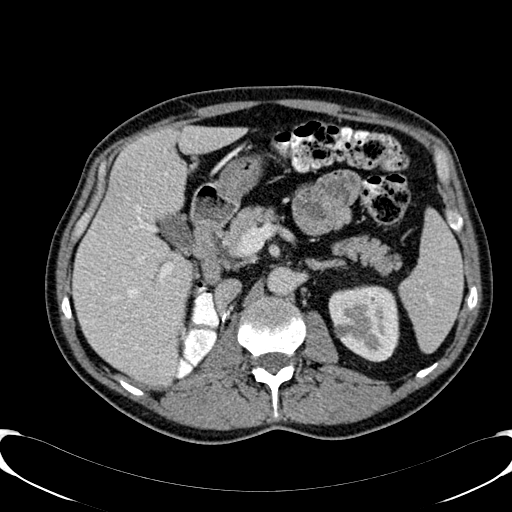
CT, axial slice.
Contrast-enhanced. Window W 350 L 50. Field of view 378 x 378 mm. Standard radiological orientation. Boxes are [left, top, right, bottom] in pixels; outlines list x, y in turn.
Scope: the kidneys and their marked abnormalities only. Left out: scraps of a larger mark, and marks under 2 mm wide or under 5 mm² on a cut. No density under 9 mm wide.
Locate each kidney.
The right kidney is not seen on this cut. Left kidney tissue: outline [361, 288, 378, 288, 386, 290, 390, 293, 394, 301, 398, 326, 396, 345, 389, 354, 390, 358, 382, 362, 369, 361, 349, 349, 343, 341, 341, 342, 341, 340, 339, 339, 340, 337, 344, 337, 348, 334, 353, 333, 354, 326, 342, 325, 334, 327, 334, 323, 331, 317, 329, 300, 331, 299, 332, 295, 334, 297, 340, 292], at the level of its upper pole.
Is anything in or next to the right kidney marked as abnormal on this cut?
No.
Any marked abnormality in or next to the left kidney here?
Yes. Abnormality of the left kidney, medial part, 14 by 11 mm, at [334, 324, 355, 338]; attenuation near 35 HU, hypodense to the adjacent parenchyma (100 HU).